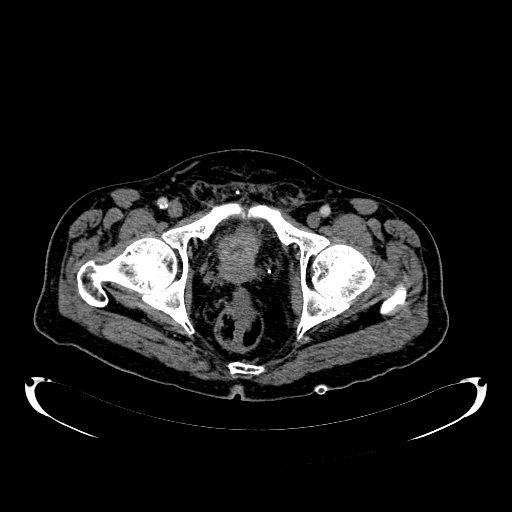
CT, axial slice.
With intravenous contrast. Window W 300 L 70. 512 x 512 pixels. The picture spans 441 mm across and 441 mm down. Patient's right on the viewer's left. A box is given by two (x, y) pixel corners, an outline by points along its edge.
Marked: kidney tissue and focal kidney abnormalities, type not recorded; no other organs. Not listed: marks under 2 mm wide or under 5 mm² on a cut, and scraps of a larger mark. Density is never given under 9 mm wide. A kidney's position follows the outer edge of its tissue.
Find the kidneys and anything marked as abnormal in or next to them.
This slice is roughly 12 cm below the level of the kidneys and shows no kidney.